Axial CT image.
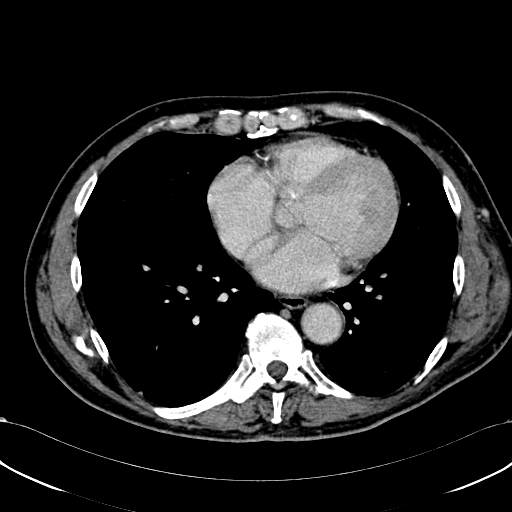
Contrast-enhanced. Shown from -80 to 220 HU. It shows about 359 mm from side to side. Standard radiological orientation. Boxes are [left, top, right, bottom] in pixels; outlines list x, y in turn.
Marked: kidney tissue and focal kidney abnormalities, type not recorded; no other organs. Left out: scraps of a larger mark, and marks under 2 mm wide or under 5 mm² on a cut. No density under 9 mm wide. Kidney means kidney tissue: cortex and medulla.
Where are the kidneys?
This slice is about 11 cm above the level of the kidneys and shows no kidney.
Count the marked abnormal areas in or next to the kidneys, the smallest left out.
None.